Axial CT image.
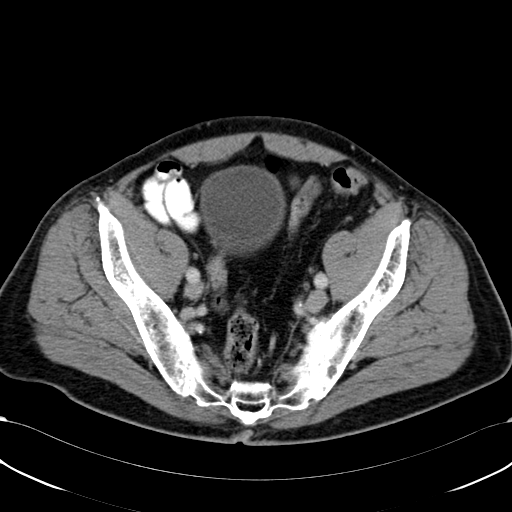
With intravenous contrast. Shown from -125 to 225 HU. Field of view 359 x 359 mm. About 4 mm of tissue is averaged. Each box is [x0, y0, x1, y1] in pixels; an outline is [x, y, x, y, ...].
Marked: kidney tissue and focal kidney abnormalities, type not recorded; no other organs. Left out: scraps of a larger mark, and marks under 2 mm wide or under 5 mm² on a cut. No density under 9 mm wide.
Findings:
The slice lies below the level of the kidneys, by roughly 10 cm; no kidney tissue is cut.